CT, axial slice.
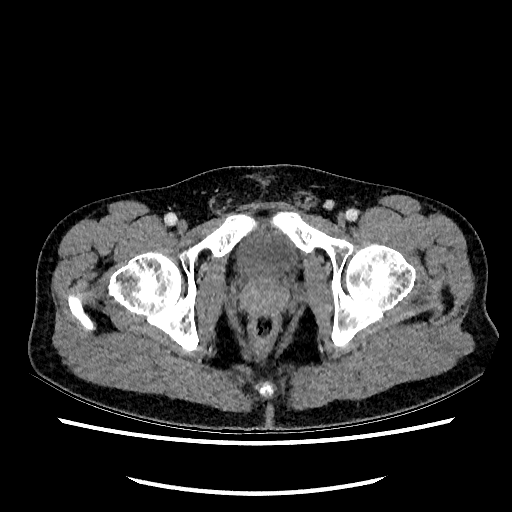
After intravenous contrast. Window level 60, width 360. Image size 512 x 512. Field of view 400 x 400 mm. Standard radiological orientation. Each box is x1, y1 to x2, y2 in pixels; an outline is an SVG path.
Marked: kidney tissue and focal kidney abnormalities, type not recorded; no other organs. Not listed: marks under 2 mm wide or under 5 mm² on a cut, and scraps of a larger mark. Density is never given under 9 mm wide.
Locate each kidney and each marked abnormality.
No kidney is on this slice, which lies about 19 cm below the level of the kidneys.